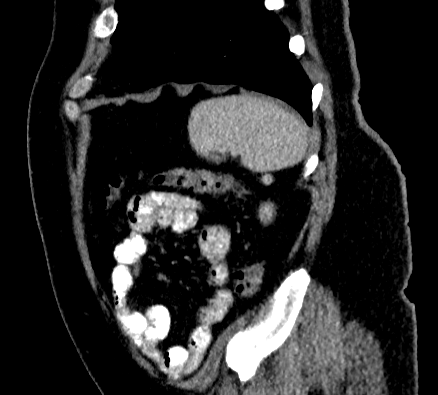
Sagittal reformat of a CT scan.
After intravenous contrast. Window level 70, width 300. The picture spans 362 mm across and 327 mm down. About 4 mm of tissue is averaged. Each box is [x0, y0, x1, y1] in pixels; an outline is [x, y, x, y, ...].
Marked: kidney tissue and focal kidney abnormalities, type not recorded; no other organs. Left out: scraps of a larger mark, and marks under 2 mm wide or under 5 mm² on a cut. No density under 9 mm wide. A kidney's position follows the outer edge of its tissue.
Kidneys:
Left kidney tissue: outline [267, 202, 271, 202, 276, 206, 276, 216, 270, 224, 264, 224, 261, 222, 259, 218, 259, 209, 262, 205, 264, 205].
No focal abnormality is recorded in the left kidney on this cut.